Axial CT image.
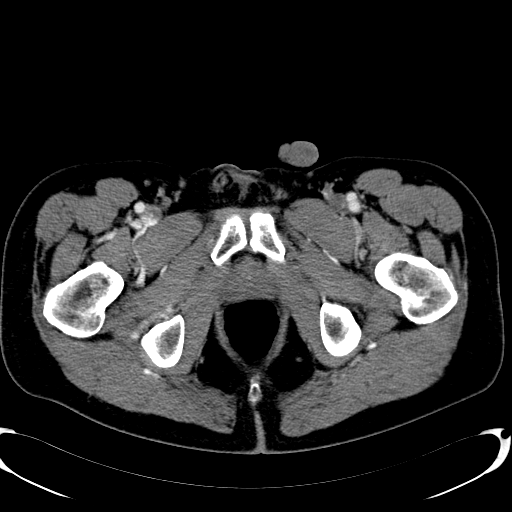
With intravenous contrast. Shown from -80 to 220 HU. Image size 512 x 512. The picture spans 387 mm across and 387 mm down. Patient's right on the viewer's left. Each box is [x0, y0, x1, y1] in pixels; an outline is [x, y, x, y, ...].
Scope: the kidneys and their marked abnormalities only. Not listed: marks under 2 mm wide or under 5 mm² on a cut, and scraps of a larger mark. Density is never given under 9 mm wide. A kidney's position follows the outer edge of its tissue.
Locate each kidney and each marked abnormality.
The slice lies below the level of the kidney, by roughly 25 cm; no kidney tissue is cut.